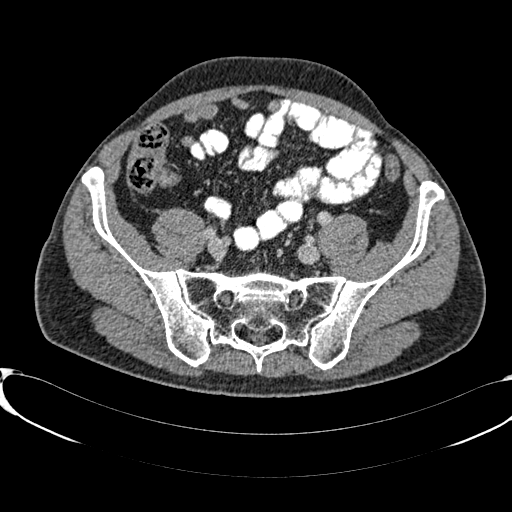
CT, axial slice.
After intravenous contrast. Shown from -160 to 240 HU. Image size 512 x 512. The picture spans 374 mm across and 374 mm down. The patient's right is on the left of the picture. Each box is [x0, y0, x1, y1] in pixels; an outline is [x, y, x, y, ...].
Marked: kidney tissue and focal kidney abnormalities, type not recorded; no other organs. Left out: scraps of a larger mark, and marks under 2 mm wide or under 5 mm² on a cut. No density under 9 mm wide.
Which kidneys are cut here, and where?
No kidney is on this slice, which lies roughly 9 cm below the level of the kidneys.
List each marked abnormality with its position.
None.